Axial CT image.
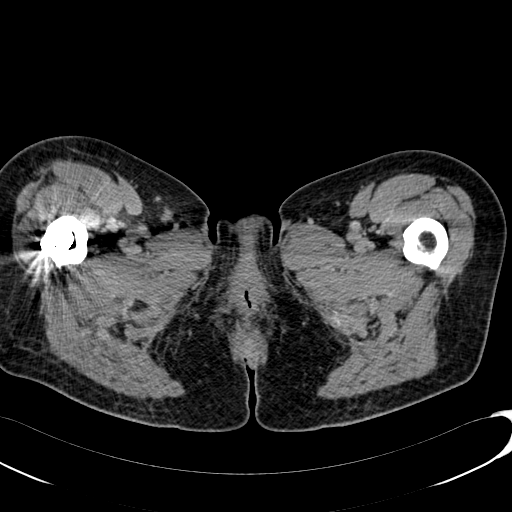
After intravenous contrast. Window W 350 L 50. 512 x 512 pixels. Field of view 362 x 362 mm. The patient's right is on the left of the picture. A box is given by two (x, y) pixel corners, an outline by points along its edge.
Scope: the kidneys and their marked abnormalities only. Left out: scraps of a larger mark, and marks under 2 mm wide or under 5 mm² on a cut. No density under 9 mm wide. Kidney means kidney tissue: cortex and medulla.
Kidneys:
The slice lies below the level of the kidneys, by roughly 26 cm; no kidney tissue is cut.